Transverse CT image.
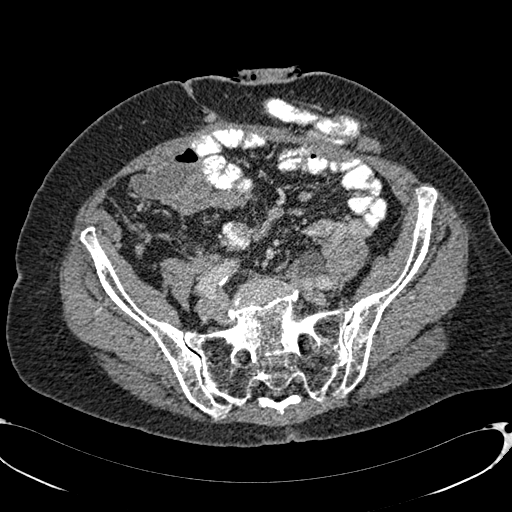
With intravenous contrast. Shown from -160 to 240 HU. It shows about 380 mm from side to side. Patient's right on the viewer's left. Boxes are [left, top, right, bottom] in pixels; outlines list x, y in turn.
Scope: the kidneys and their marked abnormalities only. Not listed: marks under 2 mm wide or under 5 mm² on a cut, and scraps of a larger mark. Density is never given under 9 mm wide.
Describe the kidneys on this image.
No kidney is on this slice, which lies about 4 cm below the level of the kidneys.